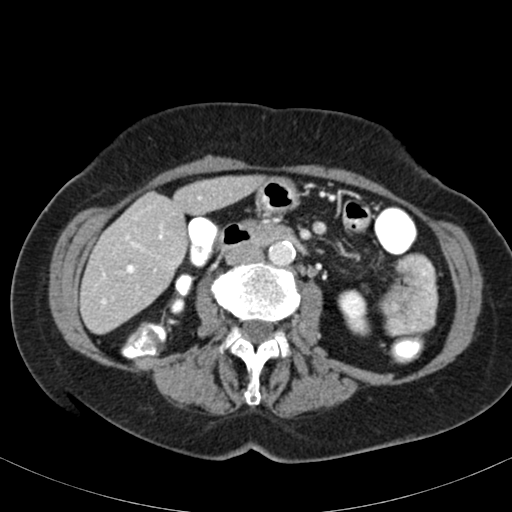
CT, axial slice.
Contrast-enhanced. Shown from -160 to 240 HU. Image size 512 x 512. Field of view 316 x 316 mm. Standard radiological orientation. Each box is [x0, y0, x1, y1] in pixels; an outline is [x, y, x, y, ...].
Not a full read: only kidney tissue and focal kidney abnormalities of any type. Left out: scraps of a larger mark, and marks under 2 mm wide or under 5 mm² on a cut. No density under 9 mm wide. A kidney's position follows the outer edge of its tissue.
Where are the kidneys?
No right kidney on this image. Left kidney [337, 288, 370, 336], cut through its lower pole.
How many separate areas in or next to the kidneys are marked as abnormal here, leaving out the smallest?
None.
No focal abnormality is marked in the left kidney on this image.